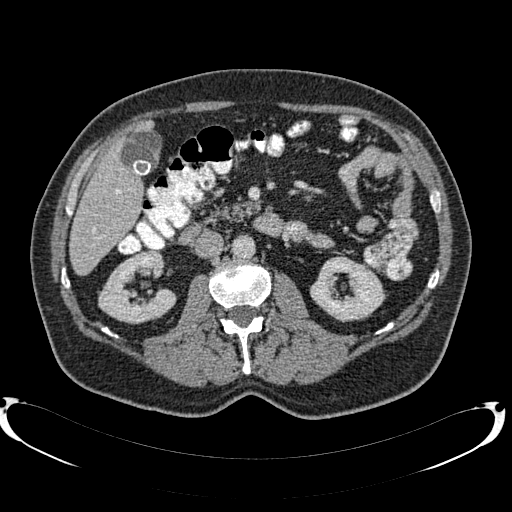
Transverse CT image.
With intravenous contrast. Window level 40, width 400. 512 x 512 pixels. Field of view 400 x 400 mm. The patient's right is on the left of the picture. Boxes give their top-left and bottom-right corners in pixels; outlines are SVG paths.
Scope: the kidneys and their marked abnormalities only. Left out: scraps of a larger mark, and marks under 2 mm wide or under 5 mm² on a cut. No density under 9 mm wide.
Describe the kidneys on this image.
Right kidney x1=97 y1=248 x2=178 y2=324, at the level of its middle third. Left kidney tissue: x1=309 y1=255 x2=385 y2=322.
No focal abnormality is marked in either kidney on this image.